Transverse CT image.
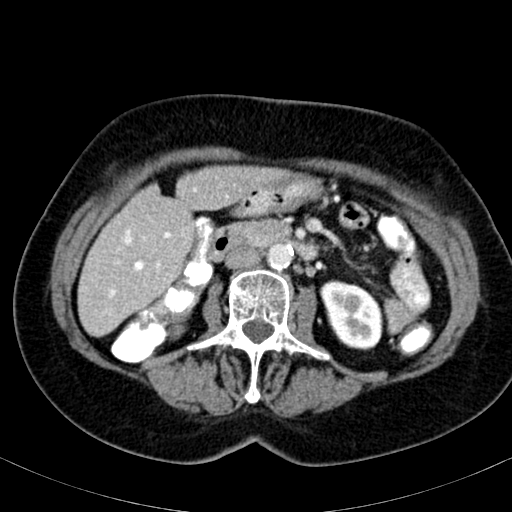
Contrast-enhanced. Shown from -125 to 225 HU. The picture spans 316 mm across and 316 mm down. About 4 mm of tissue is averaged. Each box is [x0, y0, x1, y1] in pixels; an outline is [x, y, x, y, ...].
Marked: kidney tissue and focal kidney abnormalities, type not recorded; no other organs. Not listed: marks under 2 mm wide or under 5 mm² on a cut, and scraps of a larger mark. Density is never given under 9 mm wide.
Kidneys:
Right kidney [173, 322, 185, 336]. Left kidney [319, 278, 384, 350], cut through its lower third.
No focal abnormality is marked in either kidney on this image.